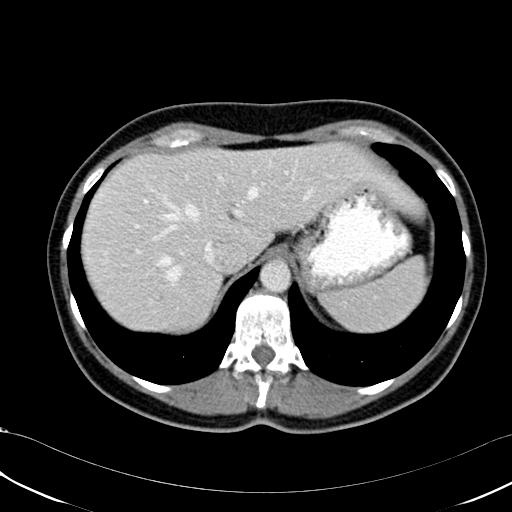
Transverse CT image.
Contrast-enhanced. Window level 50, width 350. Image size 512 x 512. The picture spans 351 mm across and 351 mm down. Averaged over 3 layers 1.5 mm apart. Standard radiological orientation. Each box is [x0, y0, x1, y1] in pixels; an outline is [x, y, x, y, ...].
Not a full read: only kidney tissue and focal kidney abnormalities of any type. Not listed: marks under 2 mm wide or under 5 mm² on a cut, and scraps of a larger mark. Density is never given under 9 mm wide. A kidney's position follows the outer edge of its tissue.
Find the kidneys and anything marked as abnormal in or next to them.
This slice is less than 3 cm above the level of the kidneys and shows no kidney.